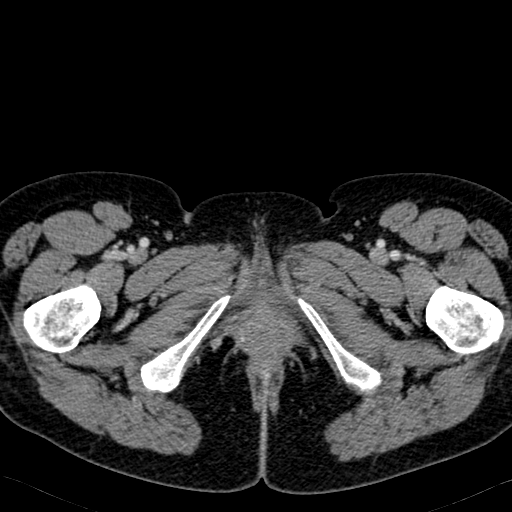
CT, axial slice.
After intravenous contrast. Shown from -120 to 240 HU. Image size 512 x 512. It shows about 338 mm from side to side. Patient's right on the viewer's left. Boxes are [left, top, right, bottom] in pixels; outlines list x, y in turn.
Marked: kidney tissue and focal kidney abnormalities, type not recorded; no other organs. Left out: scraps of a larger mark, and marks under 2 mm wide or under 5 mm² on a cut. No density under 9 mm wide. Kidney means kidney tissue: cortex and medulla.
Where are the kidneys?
The slice lies below the level of the kidneys, by roughly 21 cm; no kidney tissue is cut.
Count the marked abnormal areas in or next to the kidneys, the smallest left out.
None.